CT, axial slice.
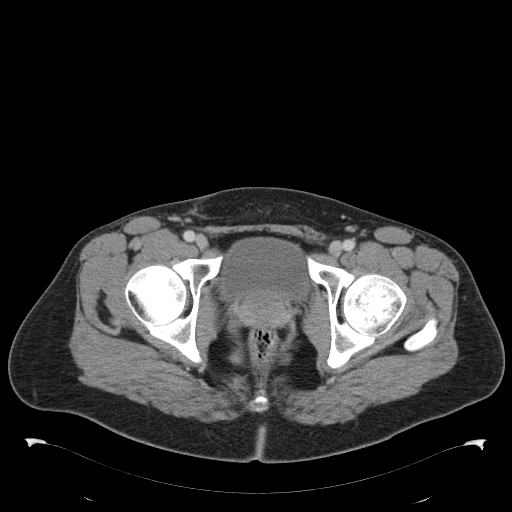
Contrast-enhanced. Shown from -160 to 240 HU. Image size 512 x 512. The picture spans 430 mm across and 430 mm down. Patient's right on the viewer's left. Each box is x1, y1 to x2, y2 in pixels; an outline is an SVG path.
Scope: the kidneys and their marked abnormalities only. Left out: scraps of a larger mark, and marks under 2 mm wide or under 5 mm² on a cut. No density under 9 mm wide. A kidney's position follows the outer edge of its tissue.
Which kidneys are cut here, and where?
No kidney is on this slice, which lies roughly 21 cm below the level of the kidneys.
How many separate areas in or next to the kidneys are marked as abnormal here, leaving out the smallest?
None.